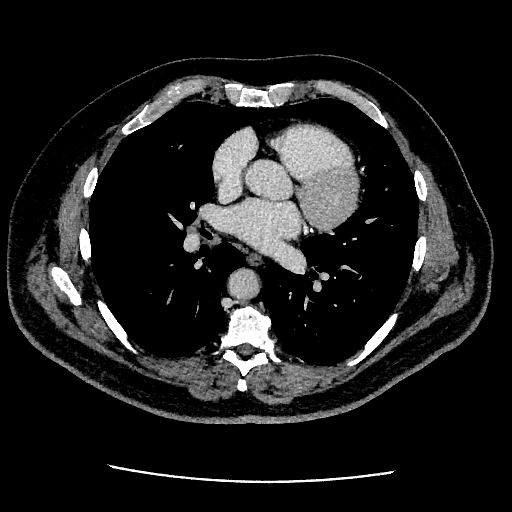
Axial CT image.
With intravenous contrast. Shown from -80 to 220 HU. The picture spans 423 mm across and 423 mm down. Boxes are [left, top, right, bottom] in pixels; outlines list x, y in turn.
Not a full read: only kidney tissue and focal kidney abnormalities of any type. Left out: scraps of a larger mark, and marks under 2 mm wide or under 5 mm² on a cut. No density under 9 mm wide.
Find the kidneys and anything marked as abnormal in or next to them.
No kidney is on this slice, which lies roughly 12 cm above the level of the kidneys.